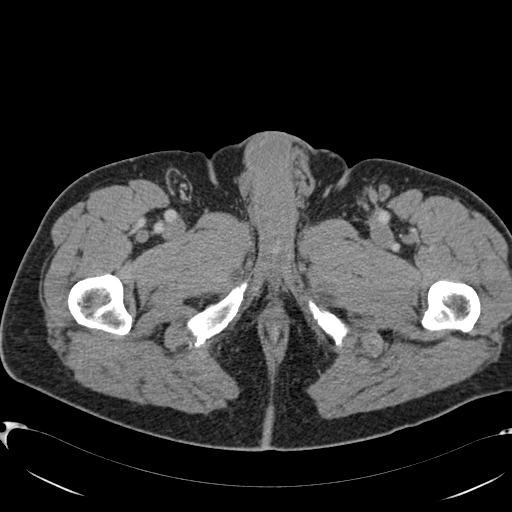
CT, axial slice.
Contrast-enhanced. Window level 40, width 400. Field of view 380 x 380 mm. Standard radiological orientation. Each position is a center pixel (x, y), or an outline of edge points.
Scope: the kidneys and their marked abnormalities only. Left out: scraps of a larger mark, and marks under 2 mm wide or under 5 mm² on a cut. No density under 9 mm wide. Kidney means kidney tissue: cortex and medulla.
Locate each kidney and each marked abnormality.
The slice lies below the level of the kidney, by roughly 25 cm; no kidney tissue is cut.